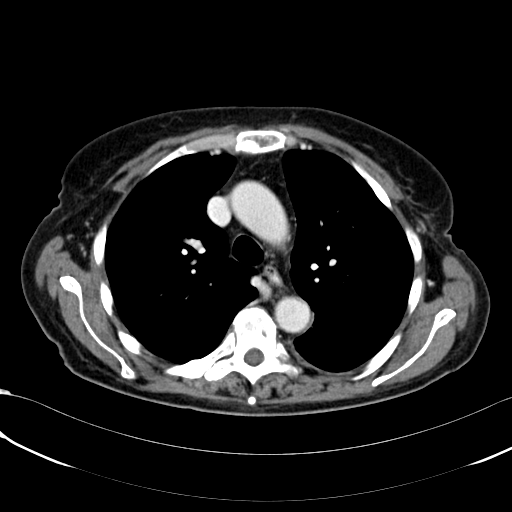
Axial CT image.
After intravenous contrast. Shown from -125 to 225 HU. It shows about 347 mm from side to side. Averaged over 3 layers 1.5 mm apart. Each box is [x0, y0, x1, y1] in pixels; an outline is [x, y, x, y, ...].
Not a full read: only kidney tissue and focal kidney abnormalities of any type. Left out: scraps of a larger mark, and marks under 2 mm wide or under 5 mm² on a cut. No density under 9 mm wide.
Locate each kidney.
No kidney is on this slice, which lies about 15 cm above the level of the kidneys.
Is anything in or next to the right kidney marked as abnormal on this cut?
No.
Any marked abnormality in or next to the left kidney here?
No.